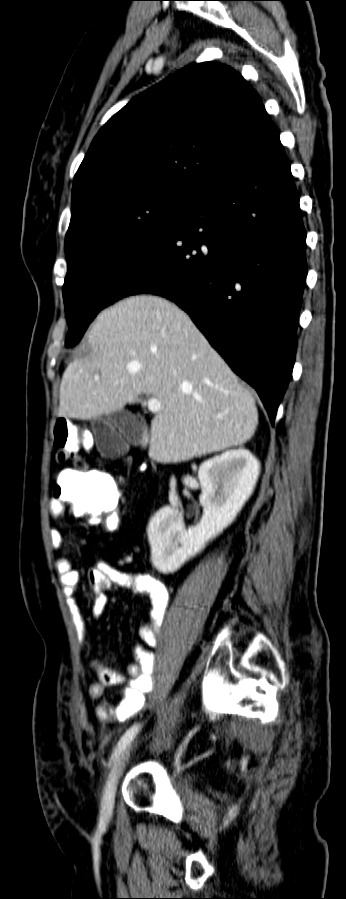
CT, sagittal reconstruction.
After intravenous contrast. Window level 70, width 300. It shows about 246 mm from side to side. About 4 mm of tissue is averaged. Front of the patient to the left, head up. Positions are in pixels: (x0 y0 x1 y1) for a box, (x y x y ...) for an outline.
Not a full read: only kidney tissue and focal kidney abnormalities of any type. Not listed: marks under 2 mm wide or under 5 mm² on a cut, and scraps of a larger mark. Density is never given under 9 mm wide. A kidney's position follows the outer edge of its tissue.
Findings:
Right kidney (146 446 262 575).
No focal abnormality is marked in the right kidney on this image.